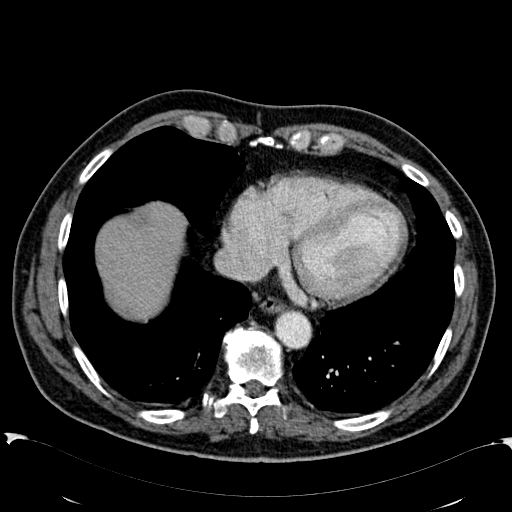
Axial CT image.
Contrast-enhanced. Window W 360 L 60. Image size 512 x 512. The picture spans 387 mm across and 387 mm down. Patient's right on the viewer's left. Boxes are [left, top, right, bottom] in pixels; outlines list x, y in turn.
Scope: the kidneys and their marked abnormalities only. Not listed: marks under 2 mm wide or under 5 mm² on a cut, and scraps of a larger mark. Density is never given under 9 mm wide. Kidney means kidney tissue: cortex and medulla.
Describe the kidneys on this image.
The slice lies above the level of the kidneys, by roughly 6 cm; no kidney tissue is cut.